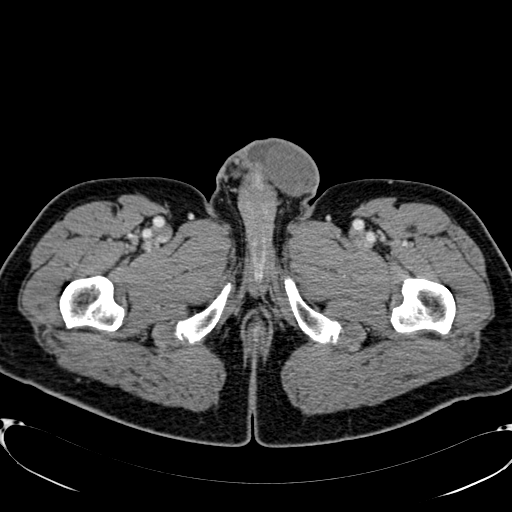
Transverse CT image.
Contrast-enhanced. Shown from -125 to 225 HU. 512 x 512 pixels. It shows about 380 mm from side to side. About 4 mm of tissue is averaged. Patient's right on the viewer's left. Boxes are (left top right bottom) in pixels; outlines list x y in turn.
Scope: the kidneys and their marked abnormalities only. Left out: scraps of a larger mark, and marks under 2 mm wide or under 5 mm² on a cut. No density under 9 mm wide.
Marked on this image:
This slice is about 25 cm below the level of the kidney and shows no kidney.